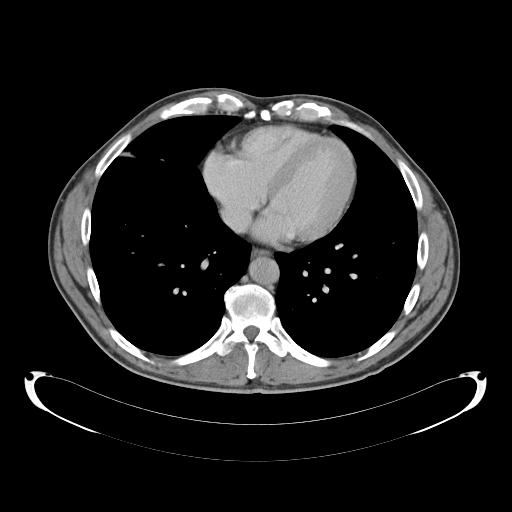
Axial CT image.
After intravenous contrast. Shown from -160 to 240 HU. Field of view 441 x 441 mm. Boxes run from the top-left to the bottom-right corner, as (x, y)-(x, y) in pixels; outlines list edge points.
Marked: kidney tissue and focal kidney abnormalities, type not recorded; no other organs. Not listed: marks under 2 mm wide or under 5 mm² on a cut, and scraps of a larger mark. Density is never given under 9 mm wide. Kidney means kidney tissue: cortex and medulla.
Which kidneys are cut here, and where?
The slice lies above the level of the kidneys, by about 9 cm; no kidney tissue is cut.
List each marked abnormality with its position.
None.